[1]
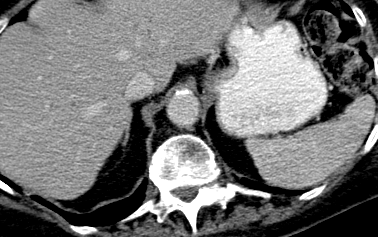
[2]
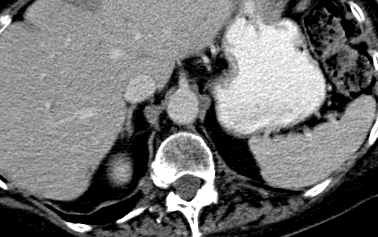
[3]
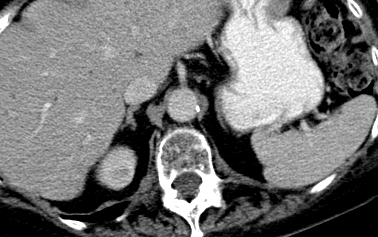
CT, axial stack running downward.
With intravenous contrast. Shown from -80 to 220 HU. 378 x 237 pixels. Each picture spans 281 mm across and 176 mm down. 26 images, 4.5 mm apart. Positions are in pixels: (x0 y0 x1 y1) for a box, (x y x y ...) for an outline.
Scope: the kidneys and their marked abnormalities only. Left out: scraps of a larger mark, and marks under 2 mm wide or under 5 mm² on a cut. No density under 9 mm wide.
Right kidney: first seen on image 2. Images 1 to 3: no abnormality recorded.
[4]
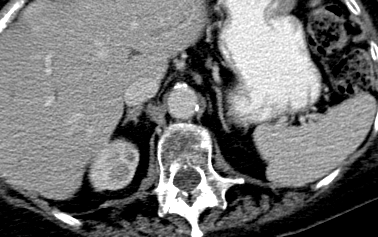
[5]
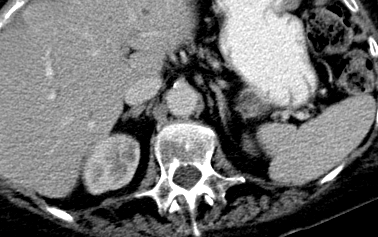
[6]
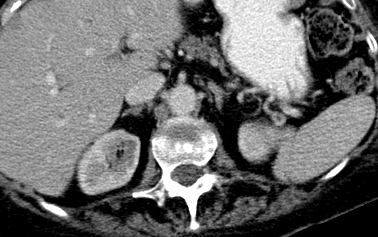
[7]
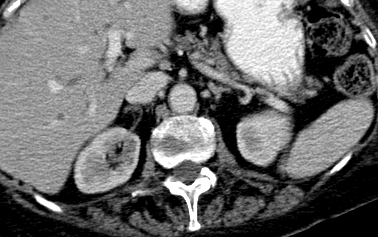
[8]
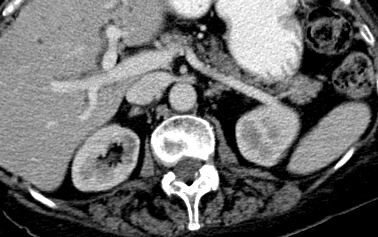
The left kidney comes into view on image 5. Image 8: right kidney (69 121 142 194) and left kidney (234 104 301 168). Images 4 to 8: no abnormality recorded.
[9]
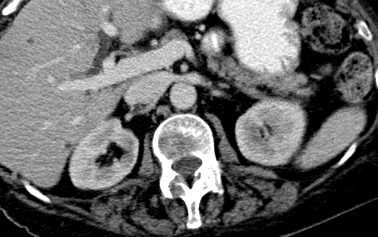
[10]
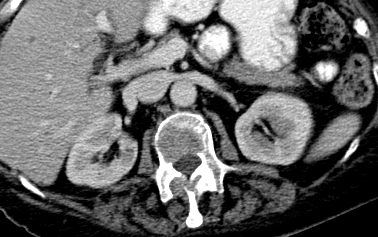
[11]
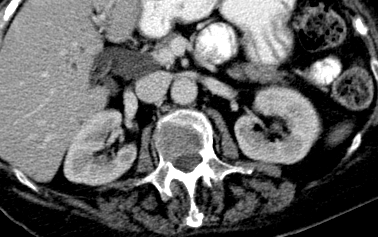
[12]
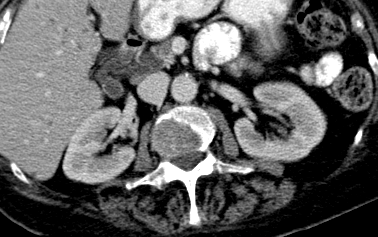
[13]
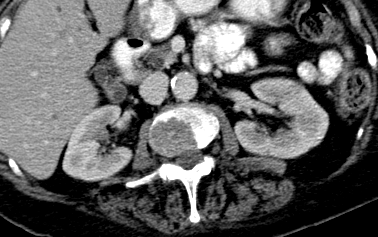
Image 9: right kidney (67 116 141 192) and left kidney (233 98 308 167). An abnormality on the left continues beyond image 13.
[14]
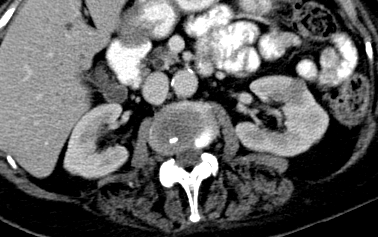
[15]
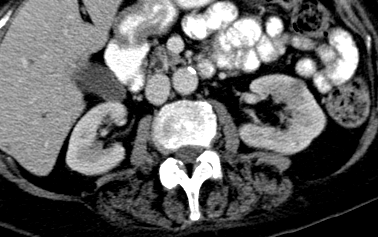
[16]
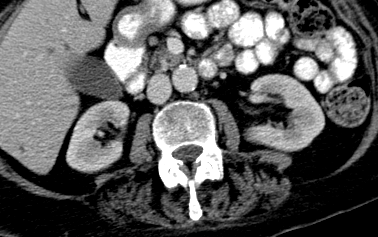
Image 16: right kidney (64 98 132 175) and left kidney (243 73 327 154). The left kidney has an abnormality of 11 mm, anterior part, at the junction of the lower pole and interpolar region, seen from image 13 to 15; on image 15 it is at (290 79 307 90).
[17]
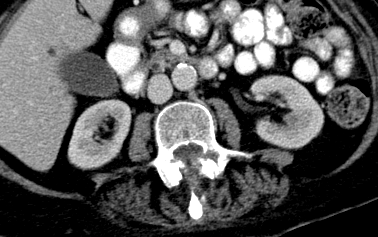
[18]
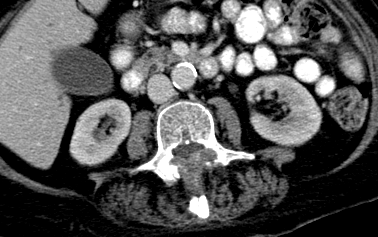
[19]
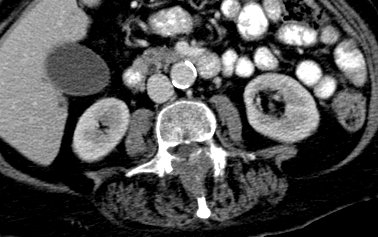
On image 17, right kidney (66 97 133 171) and left kidney (249 74 326 151). Abnormality of the right kidney, on image 18 at (76 118 81 123); under 5 mm on this cut.
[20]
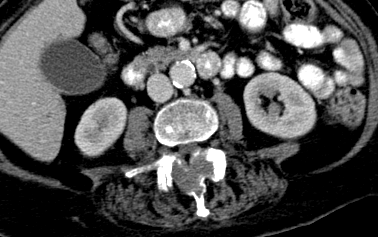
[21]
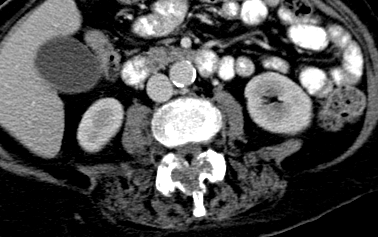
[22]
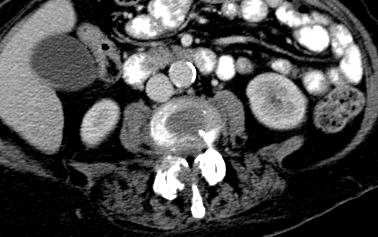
On image 20, right kidney (73 95 129 158) and left kidney (241 70 318 140). Images 20 to 22: no abnormality recorded.
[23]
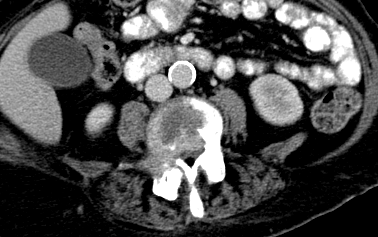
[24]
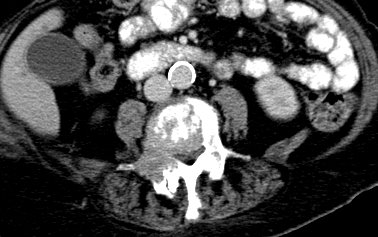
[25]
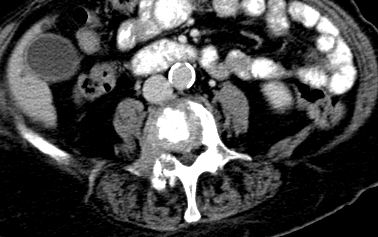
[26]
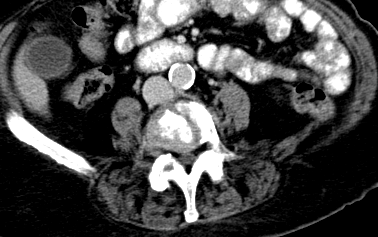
On image 25, left kidney (260 79 294 113). No abnormality is marked on images 23 to 26. Right kidney: last seen on image 23. The left kidney ends on image 25.
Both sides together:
Right kidney: about 11.5 cm long, about 130 mL of kidney tissue, one marked abnormality.
The left kidney measures about 11 cm from pole to pole (tissue volume about 150 mL), with one marked abnormality.